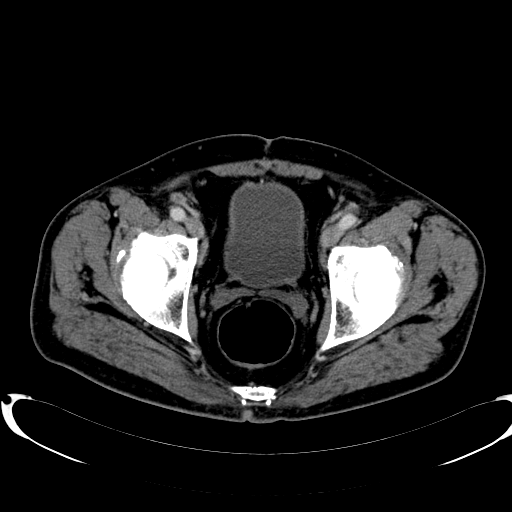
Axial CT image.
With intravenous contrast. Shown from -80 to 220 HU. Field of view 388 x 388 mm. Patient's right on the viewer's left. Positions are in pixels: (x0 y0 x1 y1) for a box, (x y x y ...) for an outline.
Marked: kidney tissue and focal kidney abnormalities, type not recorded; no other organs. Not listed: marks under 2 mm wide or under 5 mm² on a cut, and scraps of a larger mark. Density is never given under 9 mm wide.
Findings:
No kidney is on this slice, which lies roughly 13 cm below the level of the kidneys.